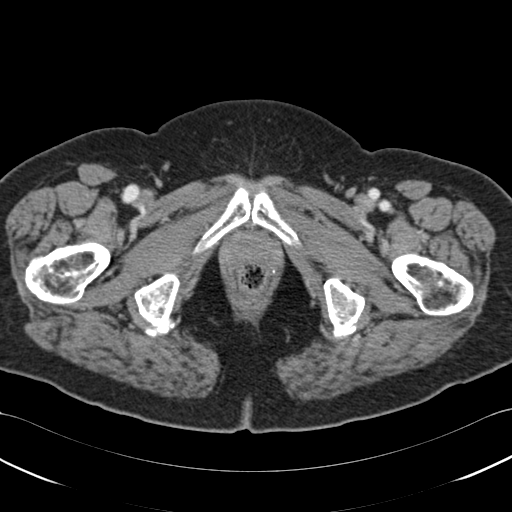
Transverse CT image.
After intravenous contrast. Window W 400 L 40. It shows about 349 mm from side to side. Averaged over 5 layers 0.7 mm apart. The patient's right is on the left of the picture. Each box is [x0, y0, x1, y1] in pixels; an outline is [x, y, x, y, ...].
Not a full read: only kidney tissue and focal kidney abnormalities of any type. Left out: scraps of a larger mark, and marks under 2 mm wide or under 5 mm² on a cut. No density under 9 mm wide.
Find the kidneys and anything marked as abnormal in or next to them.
No kidney is on this slice, which lies about 19 cm below the level of the kidneys.